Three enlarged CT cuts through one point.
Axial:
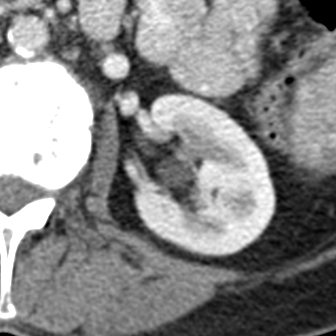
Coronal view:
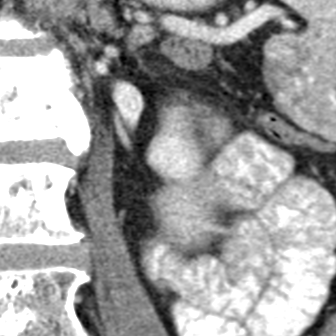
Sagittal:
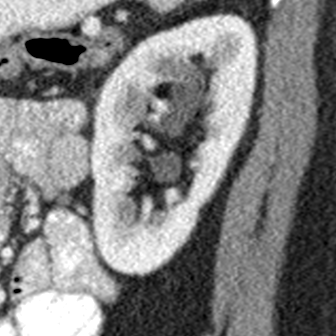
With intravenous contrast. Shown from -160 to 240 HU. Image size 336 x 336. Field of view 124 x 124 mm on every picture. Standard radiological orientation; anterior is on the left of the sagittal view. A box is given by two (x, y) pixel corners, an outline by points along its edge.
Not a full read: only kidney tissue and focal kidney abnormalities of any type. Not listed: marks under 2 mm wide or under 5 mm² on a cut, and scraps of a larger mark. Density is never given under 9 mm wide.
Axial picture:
Left kidney tissue: outline (164, 95) (188, 95) (193, 99) (212, 104) (220, 110) (232, 124) (237, 125) (246, 133) (255, 145) (255, 149) (263, 161) (263, 165) (269, 175) (275, 192) (274, 211) (273, 214) (270, 215) (269, 224) (267, 223) (252, 239) (248, 241) (247, 244) (244, 245) (245, 247) (241, 250) (229, 254) (216, 255) (206, 255) (196, 252) (168, 239) (164, 239) (153, 228) (144, 222) (138, 211) (138, 189) (142, 187) (148, 187) (171, 203) (175, 203) (182, 207) (193, 204) (195, 202) (195, 193) (201, 187) (201, 168) (205, 161) (204, 148) (199, 143) (187, 137) (171, 134) (153, 124) (153, 105); the slice crosses its middle third.
The left kidney shows no marked focal lesion here.
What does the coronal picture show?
Left kidney tissue: outline (174, 110) (183, 111) (186, 114) (191, 127) (194, 142) (201, 157) (201, 170) (204, 180) (204, 199) (212, 214) (211, 232) (206, 239) (197, 242) (186, 241) (174, 234) (165, 224) (159, 213) (159, 205) (161, 201) (170, 193) (175, 183) (154, 165) (150, 157) (150, 151) (154, 140) (161, 133) (161, 128) (167, 115).
The left kidney shows no marked focal lesion here.
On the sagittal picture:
Left kidney tissue: outline (222, 15) (243, 21) (250, 29) (250, 33) (256, 43) (256, 82) (252, 96) (251, 108) (239, 134) (229, 162) (219, 176) (214, 191) (206, 199) (200, 202) (196, 222) (190, 233) (180, 242) (166, 261) (159, 267) (152, 268) (142, 274) (120, 271) (104, 257) (98, 248) (95, 236) (95, 180) (91, 171) (91, 148) (95, 137) (95, 112) (98, 103) (113, 74) (117, 72) (127, 58) (145, 42) (175, 28) (185, 27) (201, 19).
The left kidney shows no marked focal lesion here.